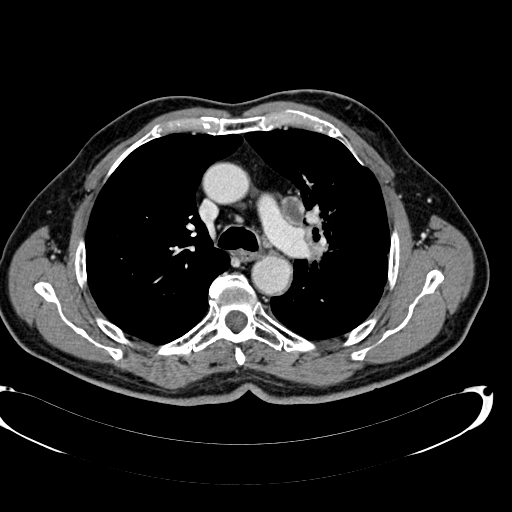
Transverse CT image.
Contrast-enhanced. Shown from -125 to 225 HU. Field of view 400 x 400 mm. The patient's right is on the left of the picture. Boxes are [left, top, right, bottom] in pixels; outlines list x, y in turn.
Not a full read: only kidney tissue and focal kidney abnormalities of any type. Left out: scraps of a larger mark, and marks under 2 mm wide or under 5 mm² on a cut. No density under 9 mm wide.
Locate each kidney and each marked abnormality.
This slice is about 20 cm above the level of the kidney and shows no kidney.